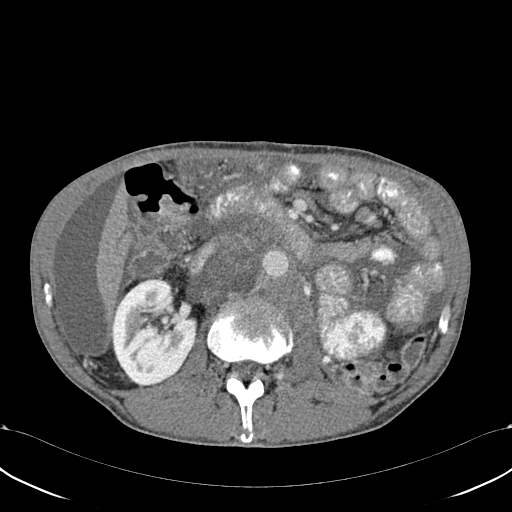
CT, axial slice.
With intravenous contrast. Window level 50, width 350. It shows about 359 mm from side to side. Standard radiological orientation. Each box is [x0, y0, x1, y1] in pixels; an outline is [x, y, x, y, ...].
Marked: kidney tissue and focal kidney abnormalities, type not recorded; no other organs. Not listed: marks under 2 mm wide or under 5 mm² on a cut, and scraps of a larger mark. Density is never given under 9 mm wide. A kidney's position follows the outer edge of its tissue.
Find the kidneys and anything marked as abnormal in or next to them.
Right kidney tissue: outline [151, 280, 167, 282, 171, 287, 172, 294, 164, 305, 163, 312, 161, 313, 161, 315, 151, 315, 145, 312, 143, 312, 140, 315, 140, 318, 142, 320, 141, 325, 144, 328, 147, 324, 153, 324, 157, 328, 158, 333, 161, 335, 166, 332, 168, 329, 172, 329, 175, 326, 175, 324, 181, 319, 195, 319, 195, 321, 197, 322, 197, 328, 195, 329, 193, 347, 191, 348, 183, 364, 177, 370, 177, 372, 175, 372, 170, 377, 164, 379, 163, 381, 156, 382, 153, 385, 141, 385, 137, 384, 137, 382, 133, 379, 128, 378, 126, 372, 121, 367, 120, 362, 117, 359, 116, 350, 114, 349, 113, 324, 114, 319, 116, 318, 117, 309, 120, 306, 121, 301, 126, 297, 128, 292, 133, 290, 135, 287, 142, 284, 143, 282]; the slice crosses its mid portion. There is no left kidney.
No lesion is recorded in the right kidney on this cut.